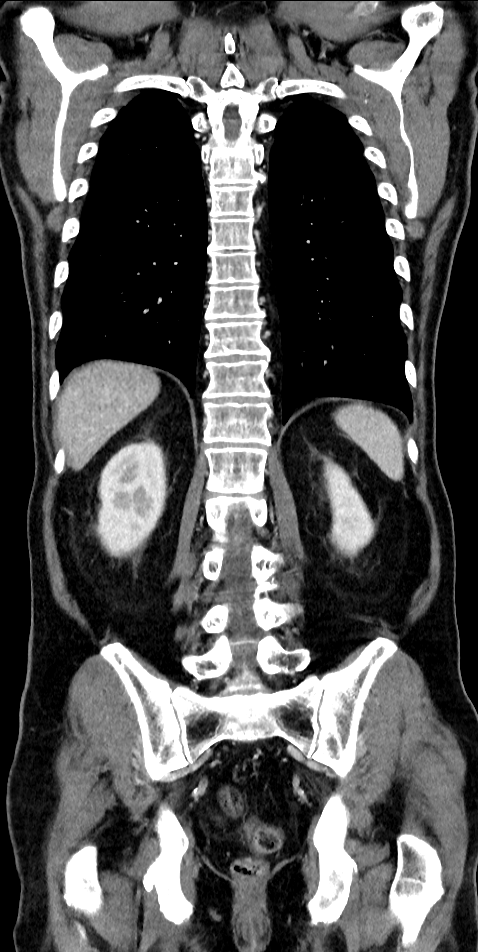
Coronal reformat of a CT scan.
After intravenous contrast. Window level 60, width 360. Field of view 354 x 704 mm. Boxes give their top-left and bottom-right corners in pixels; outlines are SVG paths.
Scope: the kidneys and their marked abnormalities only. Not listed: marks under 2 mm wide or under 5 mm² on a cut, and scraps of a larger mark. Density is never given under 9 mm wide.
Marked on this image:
Right kidney tissue: x1=94 y1=441 x2=168 y2=558. The left renal parenchyma is at x1=322 y1=460 x2=376 y2=558.
No focal abnormality is marked in either kidney on this image.